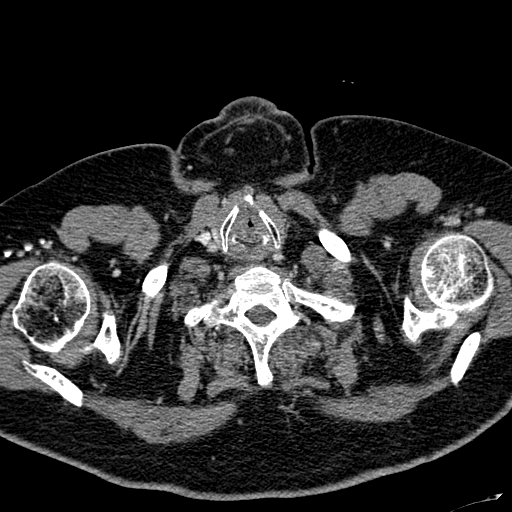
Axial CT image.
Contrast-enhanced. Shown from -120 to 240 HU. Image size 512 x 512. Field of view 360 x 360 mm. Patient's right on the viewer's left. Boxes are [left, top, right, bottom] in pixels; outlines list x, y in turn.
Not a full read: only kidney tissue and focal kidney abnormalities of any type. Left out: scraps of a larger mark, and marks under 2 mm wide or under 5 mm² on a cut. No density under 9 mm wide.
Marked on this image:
The slice lies above the level of the kidneys, by roughly 28 cm; no kidney tissue is cut.